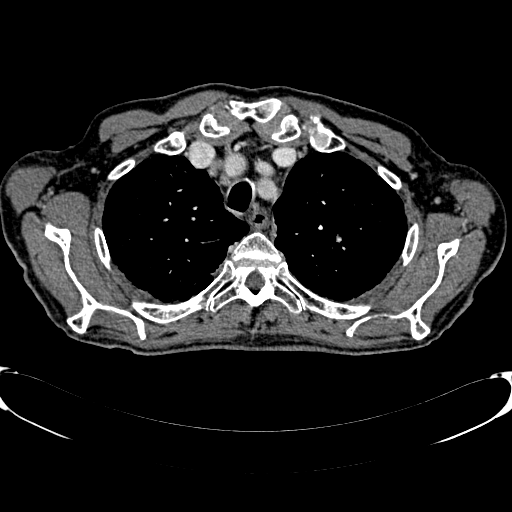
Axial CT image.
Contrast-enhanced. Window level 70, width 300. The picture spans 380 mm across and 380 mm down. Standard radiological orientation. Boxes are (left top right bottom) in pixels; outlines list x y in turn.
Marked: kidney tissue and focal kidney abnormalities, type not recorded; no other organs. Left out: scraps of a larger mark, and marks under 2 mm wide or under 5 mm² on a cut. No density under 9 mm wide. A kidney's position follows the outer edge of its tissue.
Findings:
No kidney is on this slice, which lies about 22 cm above the level of the kidneys.